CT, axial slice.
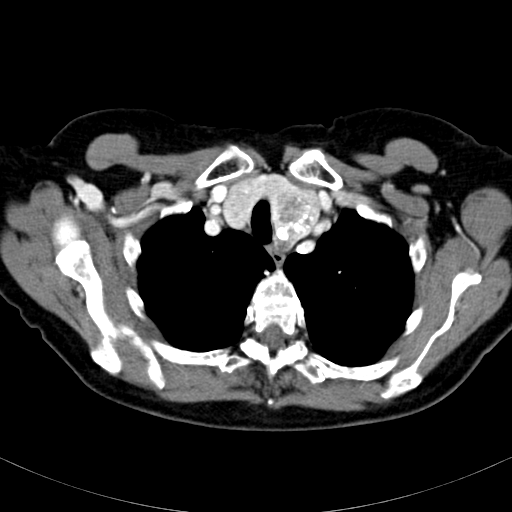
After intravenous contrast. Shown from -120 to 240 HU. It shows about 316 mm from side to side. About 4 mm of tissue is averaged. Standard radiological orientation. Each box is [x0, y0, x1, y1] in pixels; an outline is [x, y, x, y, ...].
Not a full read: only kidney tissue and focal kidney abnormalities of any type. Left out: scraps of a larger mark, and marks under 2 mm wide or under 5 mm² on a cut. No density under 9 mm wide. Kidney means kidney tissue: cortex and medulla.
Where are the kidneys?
The slice lies above the level of the kidneys, by about 16 cm; no kidney tissue is cut.
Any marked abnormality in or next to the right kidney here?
No.
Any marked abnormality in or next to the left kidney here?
No.